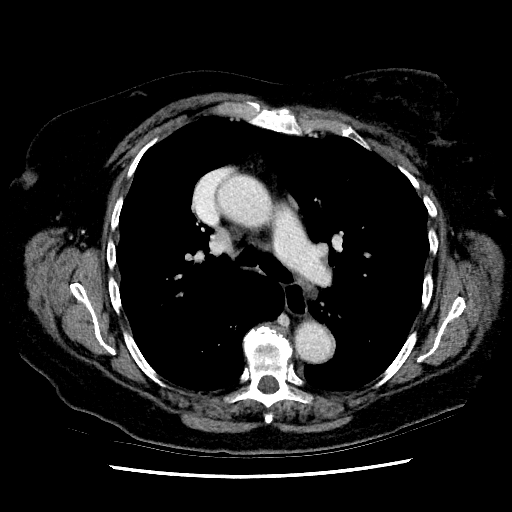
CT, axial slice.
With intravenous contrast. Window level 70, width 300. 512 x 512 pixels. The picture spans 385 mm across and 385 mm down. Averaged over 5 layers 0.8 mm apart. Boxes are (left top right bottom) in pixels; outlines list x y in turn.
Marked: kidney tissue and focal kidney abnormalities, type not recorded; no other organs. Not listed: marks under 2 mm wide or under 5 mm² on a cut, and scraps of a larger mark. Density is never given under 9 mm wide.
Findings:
The slice lies above the level of the kidneys, by roughly 11 cm; no kidney tissue is cut.